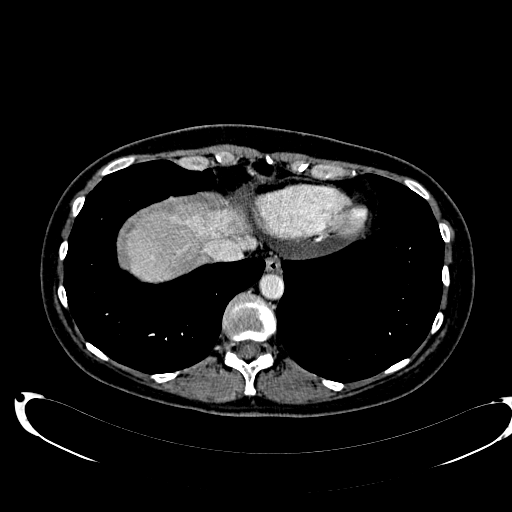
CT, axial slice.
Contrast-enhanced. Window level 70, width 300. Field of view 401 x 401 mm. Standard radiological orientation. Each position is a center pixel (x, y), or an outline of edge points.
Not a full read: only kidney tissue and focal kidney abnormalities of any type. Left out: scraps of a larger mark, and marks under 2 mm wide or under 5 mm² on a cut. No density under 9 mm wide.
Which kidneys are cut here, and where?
The slice lies above the level of the kidneys, by roughly 5 cm; no kidney tissue is cut.
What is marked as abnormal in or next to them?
None.